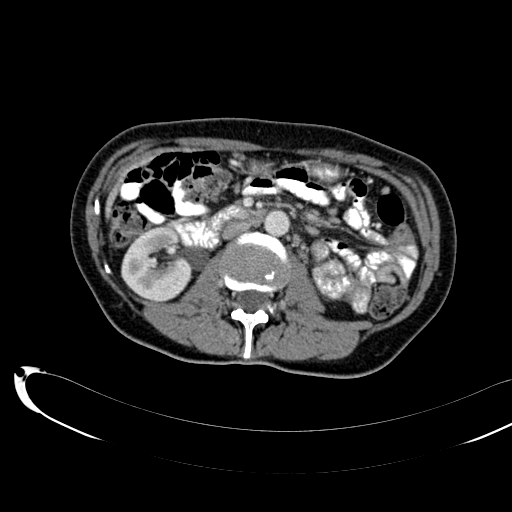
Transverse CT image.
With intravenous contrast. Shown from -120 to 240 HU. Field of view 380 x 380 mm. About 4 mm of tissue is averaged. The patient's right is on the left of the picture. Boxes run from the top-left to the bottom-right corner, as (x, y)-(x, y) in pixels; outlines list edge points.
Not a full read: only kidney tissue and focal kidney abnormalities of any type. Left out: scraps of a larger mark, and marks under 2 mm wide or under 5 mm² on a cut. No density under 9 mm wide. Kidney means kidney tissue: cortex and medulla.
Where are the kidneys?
Right kidney tissue: outline (157, 228) (171, 229) (178, 235) (178, 245) (176, 242) (171, 246) (171, 244) (170, 243) (166, 247) (163, 247) (158, 251) (153, 252) (150, 256) (150, 258) (156, 260) (156, 263) (158, 264) (159, 268) (165, 268) (171, 261) (175, 259) (186, 260) (190, 267) (190, 279) (185, 288) (174, 298) (167, 300) (150, 300) (141, 298) (134, 291) (131, 290) (131, 288) (125, 282) (124, 277) (122, 277) (121, 274) (121, 265) (131, 245) (141, 234). The left kidney is not seen on this cut.
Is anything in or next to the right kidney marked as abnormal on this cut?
No. No focal lesion is recorded in the right kidney on this cut.
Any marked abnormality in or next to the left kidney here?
No.